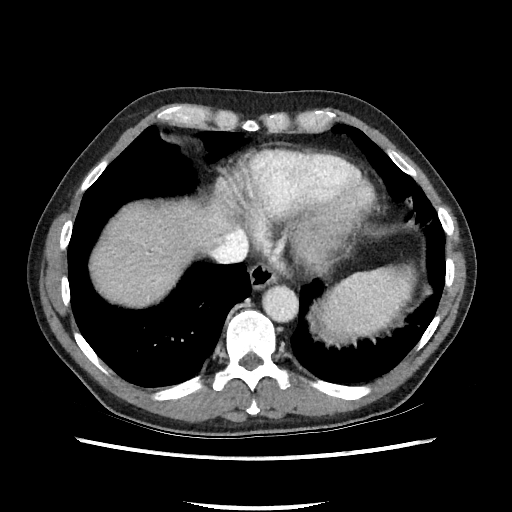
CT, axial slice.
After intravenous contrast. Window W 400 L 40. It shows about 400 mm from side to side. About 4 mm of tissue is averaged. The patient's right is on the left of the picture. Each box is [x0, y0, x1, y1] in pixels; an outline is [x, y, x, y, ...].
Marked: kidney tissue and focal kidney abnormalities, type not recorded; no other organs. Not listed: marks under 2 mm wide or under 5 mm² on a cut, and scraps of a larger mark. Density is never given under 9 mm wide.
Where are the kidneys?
This slice is about 6 cm above the level of the kidneys and shows no kidney.
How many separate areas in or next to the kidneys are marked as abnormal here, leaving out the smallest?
None.